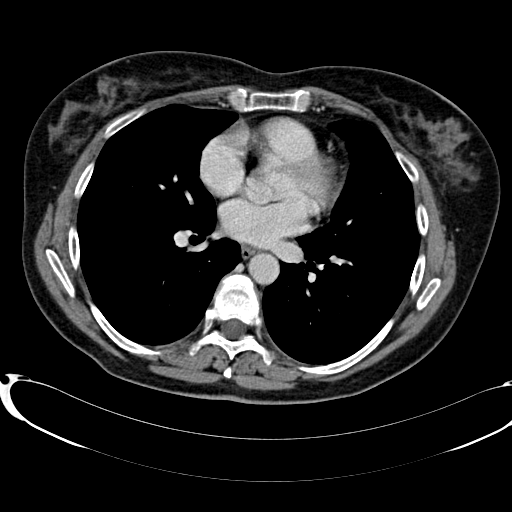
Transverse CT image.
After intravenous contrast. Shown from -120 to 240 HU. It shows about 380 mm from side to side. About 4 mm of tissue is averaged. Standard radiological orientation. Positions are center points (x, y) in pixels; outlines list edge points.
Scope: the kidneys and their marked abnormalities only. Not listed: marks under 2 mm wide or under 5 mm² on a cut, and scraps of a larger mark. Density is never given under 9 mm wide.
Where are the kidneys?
The slice lies above the level of the kidneys, by about 14 cm; no kidney tissue is cut.
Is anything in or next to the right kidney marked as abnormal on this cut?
No.
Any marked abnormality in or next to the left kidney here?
No.